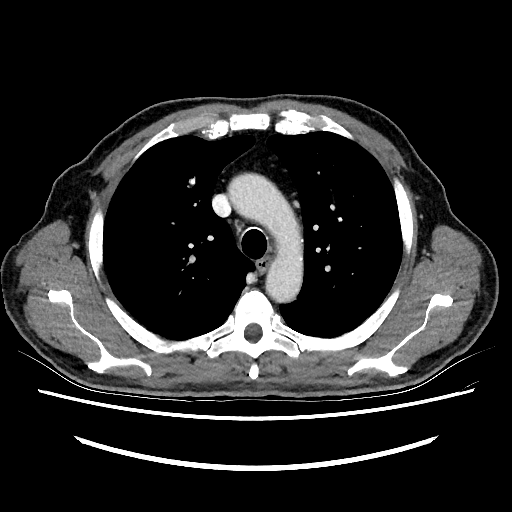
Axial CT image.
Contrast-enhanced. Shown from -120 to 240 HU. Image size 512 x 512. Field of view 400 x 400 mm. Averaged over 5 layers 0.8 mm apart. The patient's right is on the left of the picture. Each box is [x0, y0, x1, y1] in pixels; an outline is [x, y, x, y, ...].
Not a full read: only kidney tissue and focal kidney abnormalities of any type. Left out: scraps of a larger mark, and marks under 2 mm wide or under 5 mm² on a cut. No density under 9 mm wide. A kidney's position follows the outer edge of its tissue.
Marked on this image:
The slice lies above the level of the kidneys, by about 16 cm; no kidney tissue is cut.